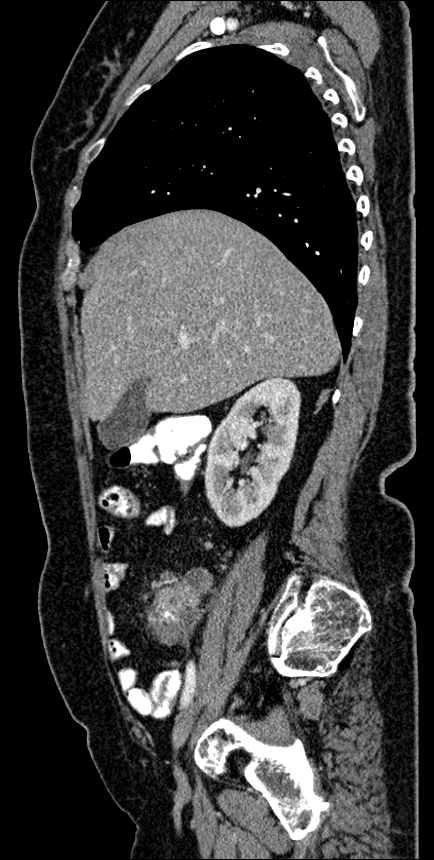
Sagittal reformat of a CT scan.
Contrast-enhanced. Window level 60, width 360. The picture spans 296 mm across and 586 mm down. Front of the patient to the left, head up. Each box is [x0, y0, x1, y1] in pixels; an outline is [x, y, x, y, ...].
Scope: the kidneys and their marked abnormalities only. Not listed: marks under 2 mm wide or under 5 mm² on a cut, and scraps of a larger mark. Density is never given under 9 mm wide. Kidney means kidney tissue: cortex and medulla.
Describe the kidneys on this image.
Right kidney tissue: [203, 375, 303, 530].
| Finding and side | Description | Size on this cut | Attenuation | Position |
|---|---|---|---|---|
| lesion, right kidney | under 5 mm on this cut | - | - | [252, 498, 258, 504] |